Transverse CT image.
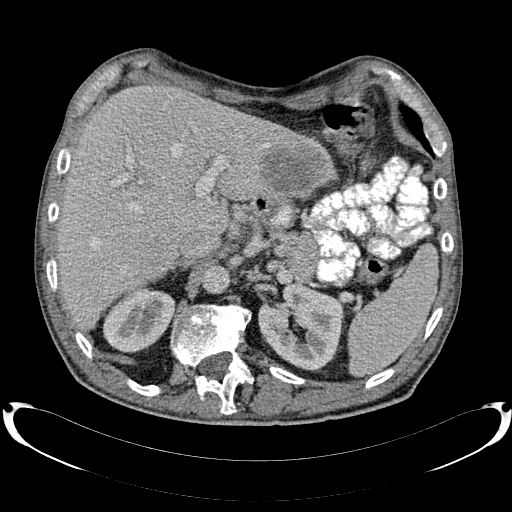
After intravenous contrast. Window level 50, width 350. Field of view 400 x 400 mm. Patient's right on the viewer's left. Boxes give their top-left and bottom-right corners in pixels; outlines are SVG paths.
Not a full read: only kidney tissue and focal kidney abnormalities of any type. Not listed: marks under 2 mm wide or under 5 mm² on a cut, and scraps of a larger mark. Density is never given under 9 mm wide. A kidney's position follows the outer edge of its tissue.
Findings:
The right renal parenchyma is at x1=102 y1=289 x2=176 y2=354, cut through its upper pole. The left renal parenchyma is at x1=256 y1=282 x2=345 y2=372.
No focal abnormality is marked in either kidney on this image.